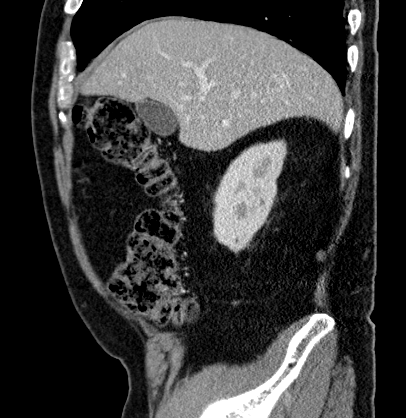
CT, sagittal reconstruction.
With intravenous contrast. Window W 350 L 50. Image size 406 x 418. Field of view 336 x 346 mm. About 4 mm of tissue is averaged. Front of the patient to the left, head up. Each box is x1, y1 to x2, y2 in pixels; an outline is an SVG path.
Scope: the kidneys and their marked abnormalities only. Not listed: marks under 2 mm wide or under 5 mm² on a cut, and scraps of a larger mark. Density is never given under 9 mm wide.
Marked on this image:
Right kidney tissue: outline M277 141H282L285 144V148L282 169L279 176L278 190L270 214L246 247L233 249L229 247L218 236L214 227L213 216L219 187L226 172L245 150L253 145L272 143Z.
Right renal lesion, at x1=239 y1=211 x2=246 y2=218; under 5 mm on this cut. Lesion of the right kidney, at x1=259 y1=199 x2=266 y2=206; smaller than 5 mm in this plane.